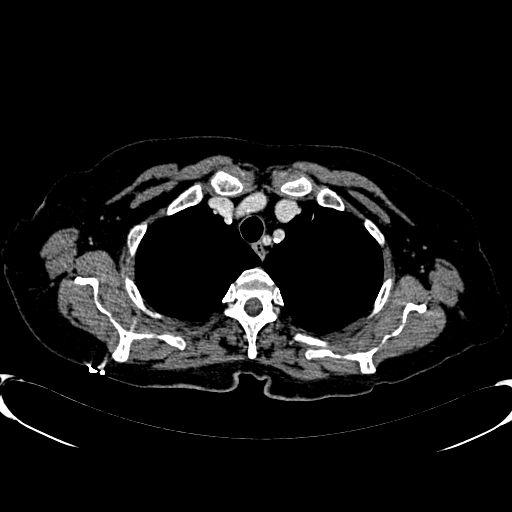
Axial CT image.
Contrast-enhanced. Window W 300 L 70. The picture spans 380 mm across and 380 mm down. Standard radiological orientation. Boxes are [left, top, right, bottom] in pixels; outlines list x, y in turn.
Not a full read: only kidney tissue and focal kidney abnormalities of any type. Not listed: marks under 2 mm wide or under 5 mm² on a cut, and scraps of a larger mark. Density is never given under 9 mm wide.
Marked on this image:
The slice lies above the level of the kidney, by roughly 26 cm; no kidney tissue is cut.